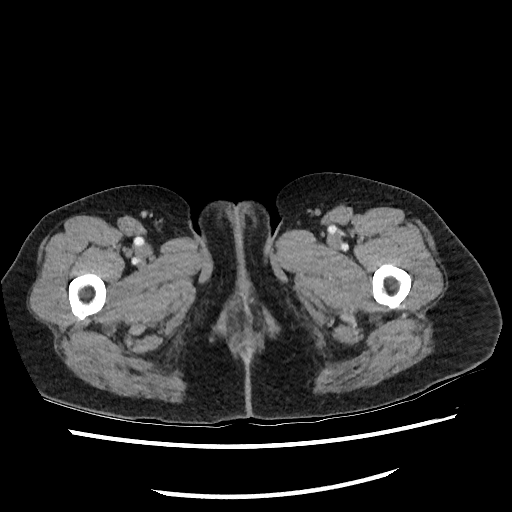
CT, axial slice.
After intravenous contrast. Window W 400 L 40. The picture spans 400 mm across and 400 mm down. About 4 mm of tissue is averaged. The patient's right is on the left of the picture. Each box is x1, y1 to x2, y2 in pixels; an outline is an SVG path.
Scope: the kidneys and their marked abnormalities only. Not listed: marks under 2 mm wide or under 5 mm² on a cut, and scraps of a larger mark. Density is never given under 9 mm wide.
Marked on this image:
The slice lies below the level of the kidneys, by roughly 21 cm; no kidney tissue is cut.